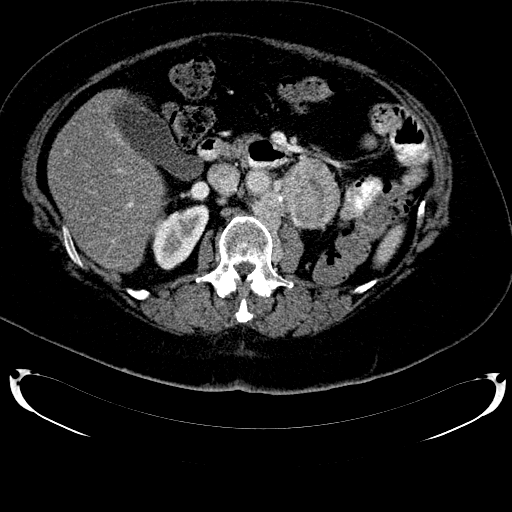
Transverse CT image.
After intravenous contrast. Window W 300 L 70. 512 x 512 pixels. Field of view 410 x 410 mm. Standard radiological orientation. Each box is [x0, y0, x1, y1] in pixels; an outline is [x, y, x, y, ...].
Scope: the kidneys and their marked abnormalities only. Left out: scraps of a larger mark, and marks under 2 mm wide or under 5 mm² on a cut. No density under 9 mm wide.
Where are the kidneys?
Right kidney [151, 204, 210, 271]. No left kidney on this image.
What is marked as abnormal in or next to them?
No focal abnormality is recorded in the right kidney on this cut.